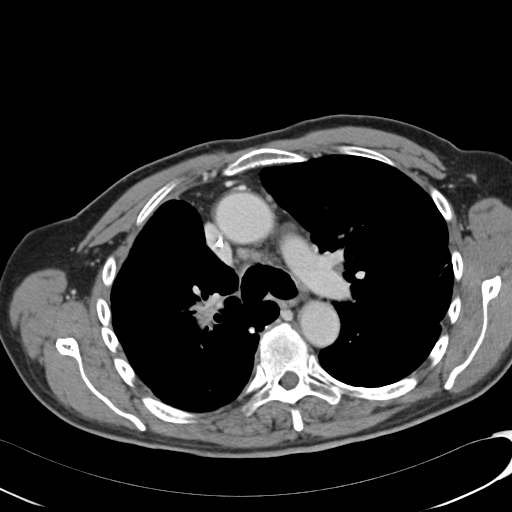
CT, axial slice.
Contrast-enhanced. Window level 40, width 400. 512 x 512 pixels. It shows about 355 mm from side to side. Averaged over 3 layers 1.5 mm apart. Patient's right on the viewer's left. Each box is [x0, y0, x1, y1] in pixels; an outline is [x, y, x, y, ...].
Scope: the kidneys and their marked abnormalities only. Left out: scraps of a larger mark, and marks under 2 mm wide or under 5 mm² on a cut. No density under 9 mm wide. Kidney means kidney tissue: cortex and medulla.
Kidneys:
This slice is about 17 cm above the level of the kidneys and shows no kidney.